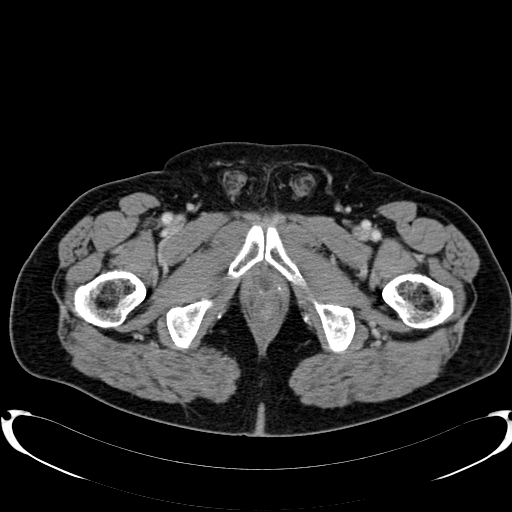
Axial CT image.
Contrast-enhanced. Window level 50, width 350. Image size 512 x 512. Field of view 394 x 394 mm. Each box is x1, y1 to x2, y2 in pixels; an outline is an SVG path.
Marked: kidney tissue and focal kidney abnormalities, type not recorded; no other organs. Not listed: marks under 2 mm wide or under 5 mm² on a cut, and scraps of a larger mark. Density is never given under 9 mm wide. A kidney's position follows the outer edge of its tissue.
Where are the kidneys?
No kidney is on this slice, which lies about 21 cm below the level of the kidneys.
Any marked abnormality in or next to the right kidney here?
No.
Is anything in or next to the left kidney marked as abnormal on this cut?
No.